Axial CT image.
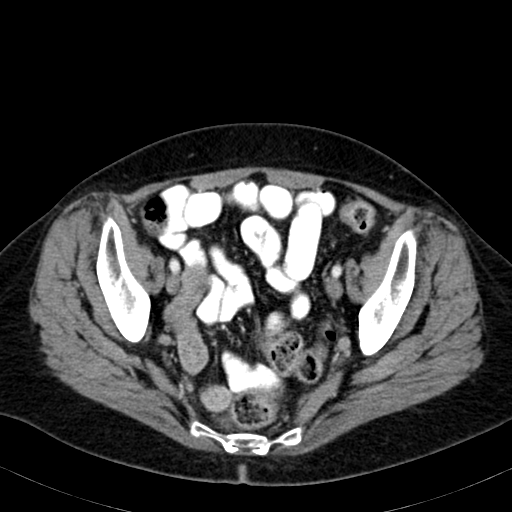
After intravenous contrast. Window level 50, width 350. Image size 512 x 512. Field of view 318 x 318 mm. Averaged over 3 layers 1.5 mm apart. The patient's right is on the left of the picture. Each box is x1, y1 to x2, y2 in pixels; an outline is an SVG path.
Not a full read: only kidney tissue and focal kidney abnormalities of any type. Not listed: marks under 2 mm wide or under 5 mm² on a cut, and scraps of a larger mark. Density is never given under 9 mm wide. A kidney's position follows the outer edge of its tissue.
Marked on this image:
No kidney is on this slice, which lies about 14 cm below the level of the kidneys.